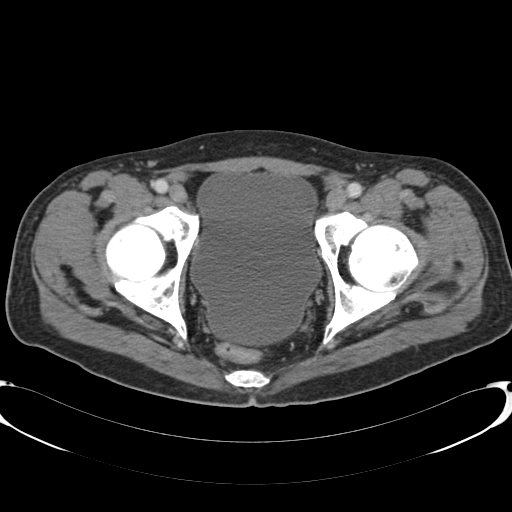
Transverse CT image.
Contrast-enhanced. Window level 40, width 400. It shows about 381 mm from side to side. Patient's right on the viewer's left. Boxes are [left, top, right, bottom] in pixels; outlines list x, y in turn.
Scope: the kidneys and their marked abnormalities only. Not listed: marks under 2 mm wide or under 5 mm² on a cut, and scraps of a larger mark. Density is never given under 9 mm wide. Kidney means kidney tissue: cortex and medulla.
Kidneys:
This slice is roughly 18 cm below the level of the kidneys and shows no kidney.